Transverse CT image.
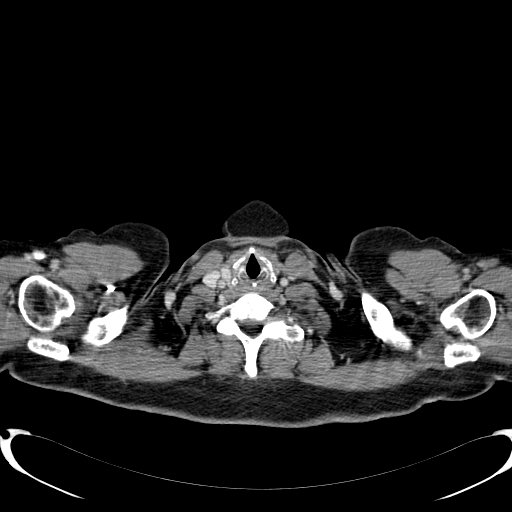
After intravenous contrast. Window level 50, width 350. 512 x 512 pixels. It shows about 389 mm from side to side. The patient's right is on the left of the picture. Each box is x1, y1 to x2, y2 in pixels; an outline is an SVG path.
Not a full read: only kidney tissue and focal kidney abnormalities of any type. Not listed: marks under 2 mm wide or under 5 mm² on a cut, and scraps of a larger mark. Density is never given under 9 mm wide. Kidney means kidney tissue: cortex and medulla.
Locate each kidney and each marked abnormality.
This slice is about 27 cm above the level of the kidneys and shows no kidney.